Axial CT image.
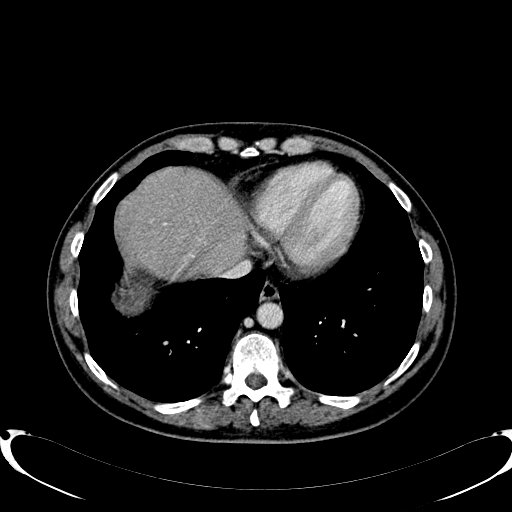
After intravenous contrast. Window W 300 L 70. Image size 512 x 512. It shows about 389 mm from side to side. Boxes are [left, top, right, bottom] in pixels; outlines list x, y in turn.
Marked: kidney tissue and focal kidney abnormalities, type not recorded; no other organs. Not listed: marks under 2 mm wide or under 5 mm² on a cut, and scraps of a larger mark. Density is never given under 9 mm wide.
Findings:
No kidney is on this slice, which lies about 6 cm above the level of the kidneys.